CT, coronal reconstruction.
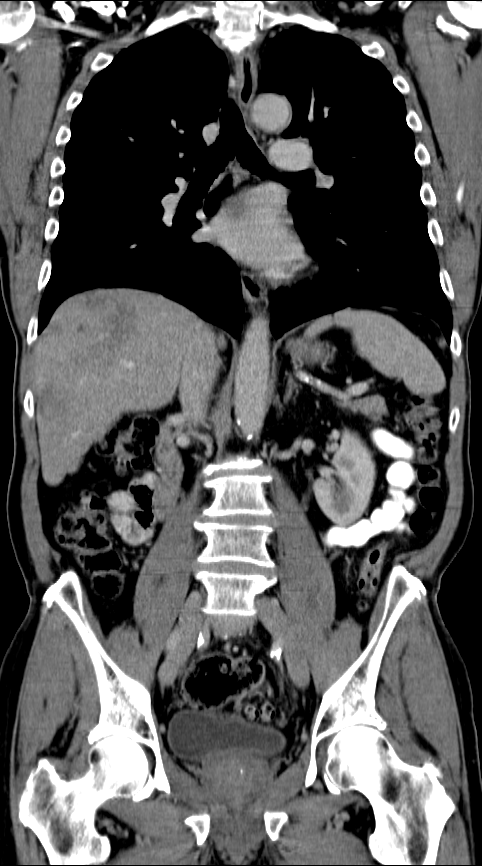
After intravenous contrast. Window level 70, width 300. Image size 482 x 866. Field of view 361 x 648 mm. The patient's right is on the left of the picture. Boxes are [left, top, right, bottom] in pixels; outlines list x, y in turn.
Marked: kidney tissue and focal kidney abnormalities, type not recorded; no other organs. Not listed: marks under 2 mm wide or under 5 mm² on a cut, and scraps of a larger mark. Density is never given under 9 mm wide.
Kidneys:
No right kidney on this image. Left kidney [312, 429, 378, 529].
The left kidney shows no marked focal abnormality here.